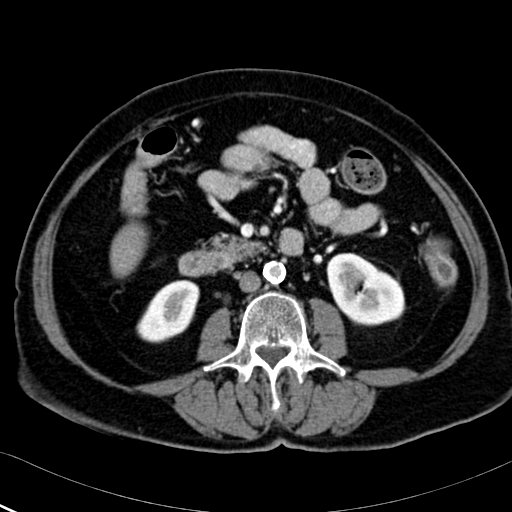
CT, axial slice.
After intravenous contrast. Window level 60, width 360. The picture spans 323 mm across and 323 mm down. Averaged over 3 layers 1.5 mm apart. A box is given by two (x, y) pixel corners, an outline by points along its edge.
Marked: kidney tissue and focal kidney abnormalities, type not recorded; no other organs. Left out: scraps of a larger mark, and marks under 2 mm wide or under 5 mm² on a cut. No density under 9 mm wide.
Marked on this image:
The right renal parenchyma is at (137, 278)-(200, 343), cut through its lower pole. The left renal parenchyma is at (325, 251)-(405, 325), cut through its lower pole.
No focal lesion is recorded in either kidney on this cut.